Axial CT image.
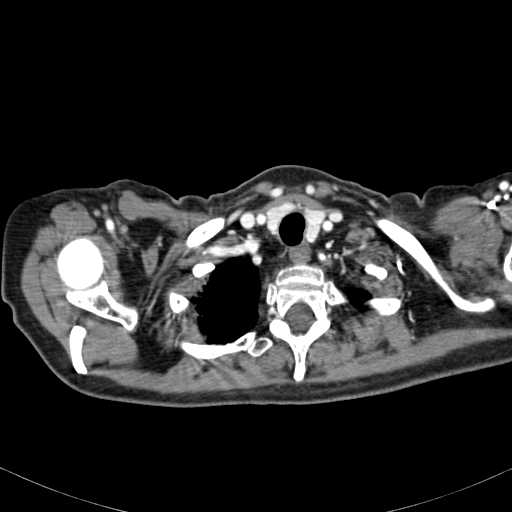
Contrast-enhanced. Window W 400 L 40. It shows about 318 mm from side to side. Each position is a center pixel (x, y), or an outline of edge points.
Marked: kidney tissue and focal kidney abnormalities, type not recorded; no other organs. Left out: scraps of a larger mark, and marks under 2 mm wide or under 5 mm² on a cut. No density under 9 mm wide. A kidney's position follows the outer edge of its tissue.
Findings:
This slice is roughly 24 cm above the level of the kidneys and shows no kidney.